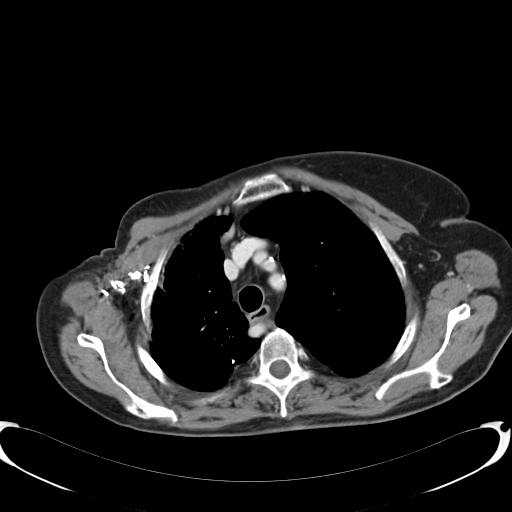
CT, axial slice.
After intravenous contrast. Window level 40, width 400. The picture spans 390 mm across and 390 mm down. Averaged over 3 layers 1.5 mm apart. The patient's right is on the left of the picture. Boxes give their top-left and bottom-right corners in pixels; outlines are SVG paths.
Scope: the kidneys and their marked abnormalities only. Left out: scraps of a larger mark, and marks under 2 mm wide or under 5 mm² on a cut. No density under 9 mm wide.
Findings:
The slice lies above the level of the kidney, by roughly 22 cm; no kidney tissue is cut.